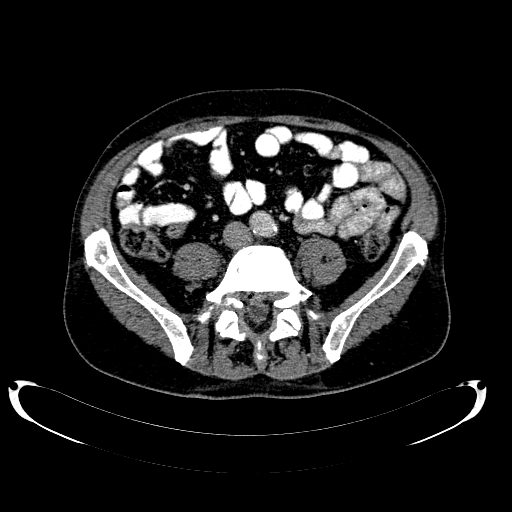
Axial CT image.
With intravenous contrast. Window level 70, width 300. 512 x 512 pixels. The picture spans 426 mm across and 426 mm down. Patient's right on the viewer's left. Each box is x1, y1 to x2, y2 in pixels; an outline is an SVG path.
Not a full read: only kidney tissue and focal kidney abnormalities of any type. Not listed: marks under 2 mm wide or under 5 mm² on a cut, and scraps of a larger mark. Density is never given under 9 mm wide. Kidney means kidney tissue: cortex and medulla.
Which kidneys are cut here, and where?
No kidney is on this slice, which lies about 3 cm below the level of the kidneys.
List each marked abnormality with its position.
None.